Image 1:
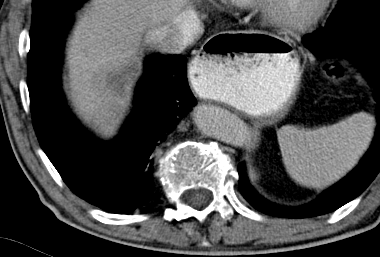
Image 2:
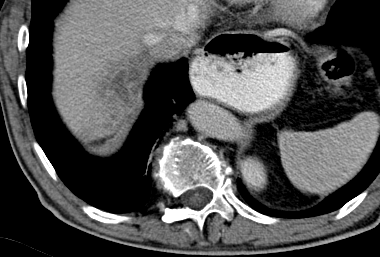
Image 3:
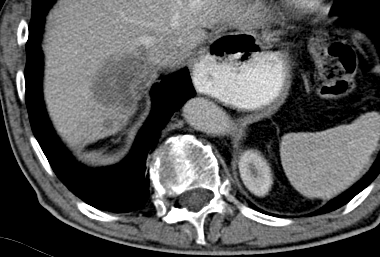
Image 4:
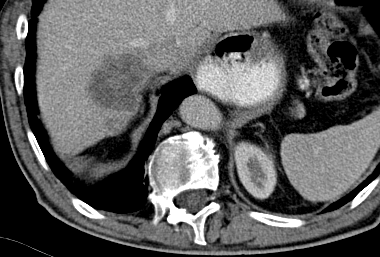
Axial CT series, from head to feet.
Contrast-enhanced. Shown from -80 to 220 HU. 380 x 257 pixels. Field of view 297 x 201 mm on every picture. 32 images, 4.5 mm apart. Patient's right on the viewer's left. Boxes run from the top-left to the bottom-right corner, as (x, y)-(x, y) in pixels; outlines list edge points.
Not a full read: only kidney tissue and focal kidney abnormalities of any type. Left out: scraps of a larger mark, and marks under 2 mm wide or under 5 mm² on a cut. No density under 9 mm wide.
The left kidney comes into view on image 2. On image 4, left kidney (234, 141)-(278, 201). No focal lesion is marked on images 1 to 4.
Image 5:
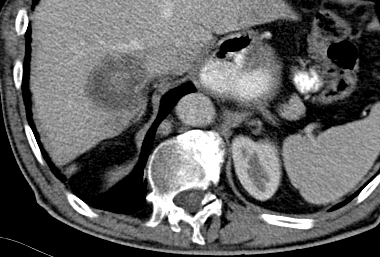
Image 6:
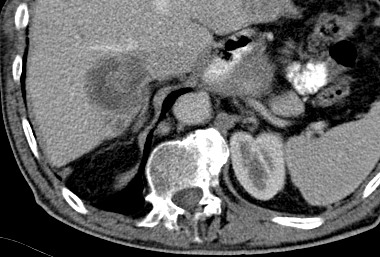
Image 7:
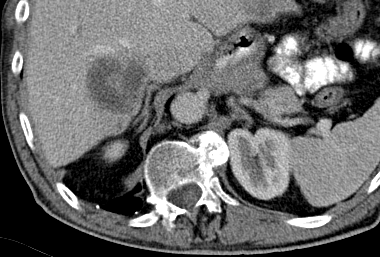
Right kidney: first seen on image 7. Image 5: left kidney (230, 134)-(283, 202). Images 5 to 7: no focal lesion recorded.
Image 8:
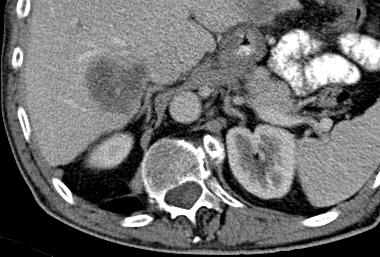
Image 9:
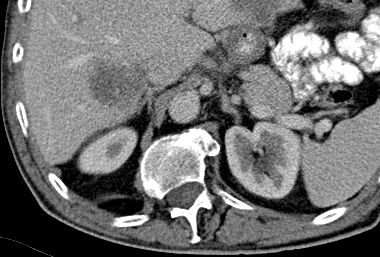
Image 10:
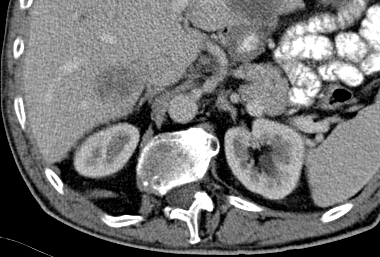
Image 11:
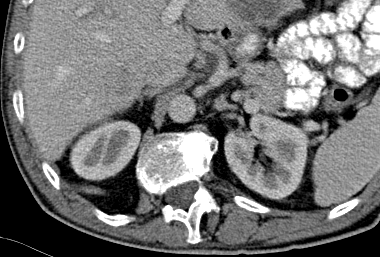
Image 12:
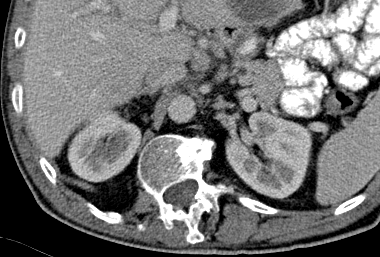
On image 10, right kidney (73, 121)-(141, 179) and left kidney (223, 116)-(306, 201). No focal lesion is marked on images 8 to 12.
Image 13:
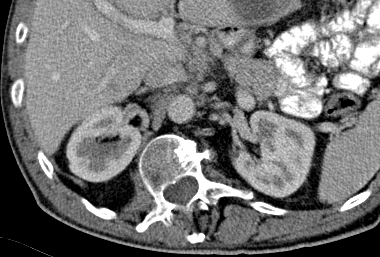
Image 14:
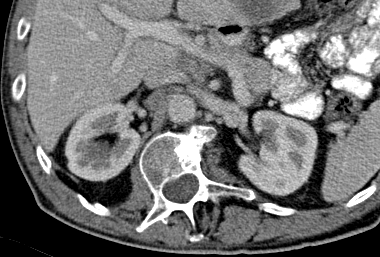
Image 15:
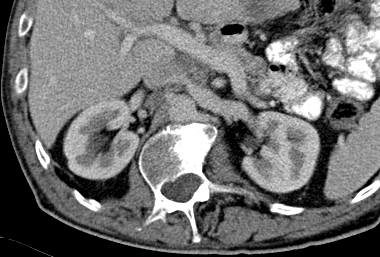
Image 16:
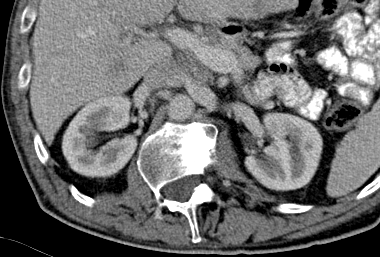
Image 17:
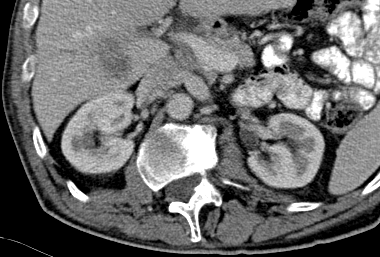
Image 14: right kidney (63, 101)-(142, 183) and left kidney (237, 109)-(320, 197). No focal lesion is marked on images 13 to 17.
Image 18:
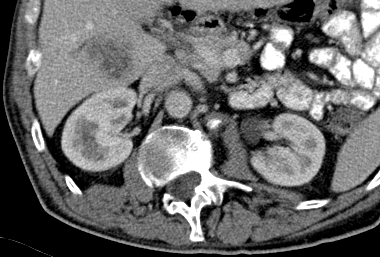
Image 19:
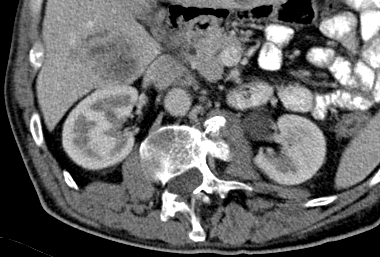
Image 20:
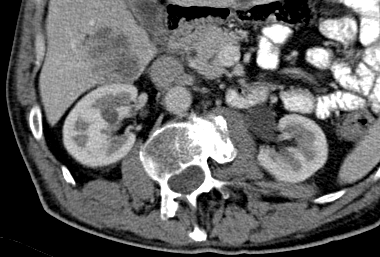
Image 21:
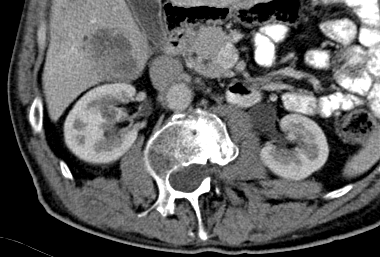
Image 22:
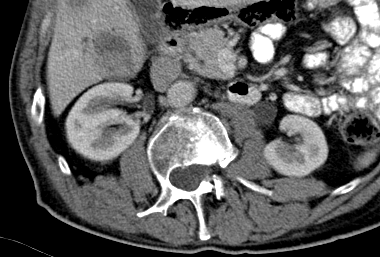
Image 20: right kidney (61, 82)-(138, 170) and left kidney (256, 112)-(330, 184). No focal lesion is marked on images 18 to 22.
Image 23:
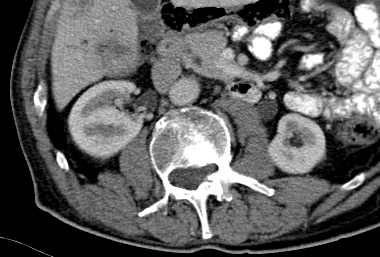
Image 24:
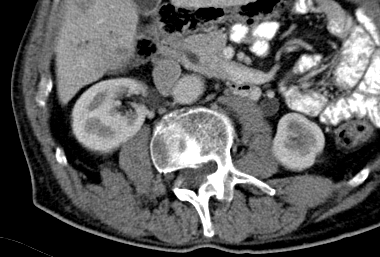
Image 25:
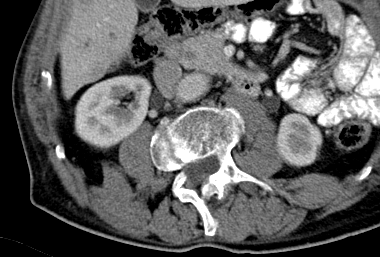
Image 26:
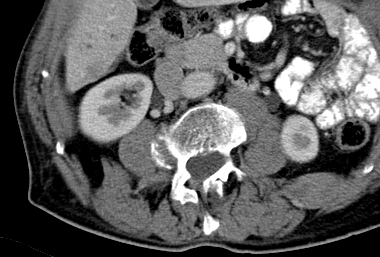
On image 24, right kidney (70, 77)-(151, 155) and left kidney (272, 111)-(327, 173). No focal lesion is marked on images 23 to 26.
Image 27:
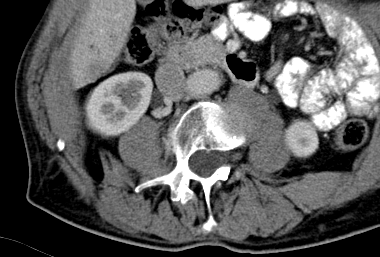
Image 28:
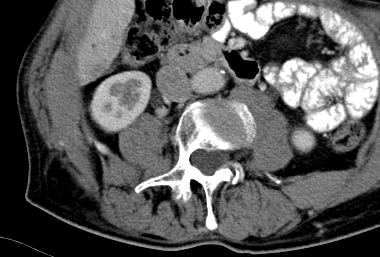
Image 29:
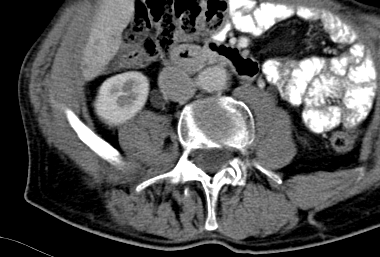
Image 29: right kidney (92, 69)-(151, 129). No focal lesion is marked on images 27 to 29. The left kidney ends on image 28.
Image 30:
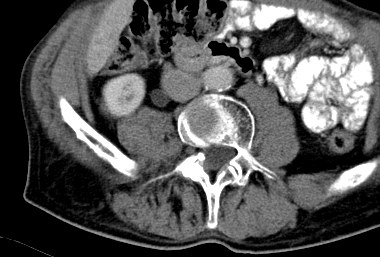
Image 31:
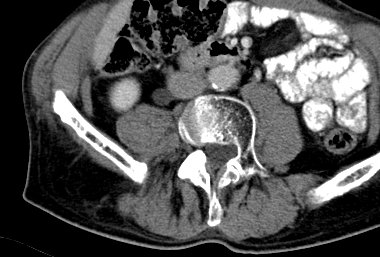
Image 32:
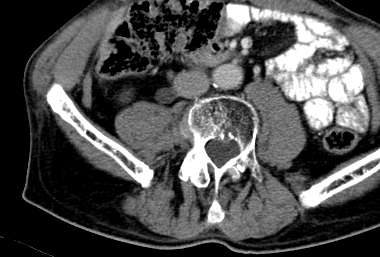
Images 30 to 32: no focal lesion recorded. The right kidney ends on image 31.
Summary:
The right kidney measures about 13 cm from pole to pole (tissue volume about 220 mL), with no marked focal lesions.
The left kidney measures about 13.5 cm from pole to pole (tissue volume about 220 mL), with no marked focal lesions.